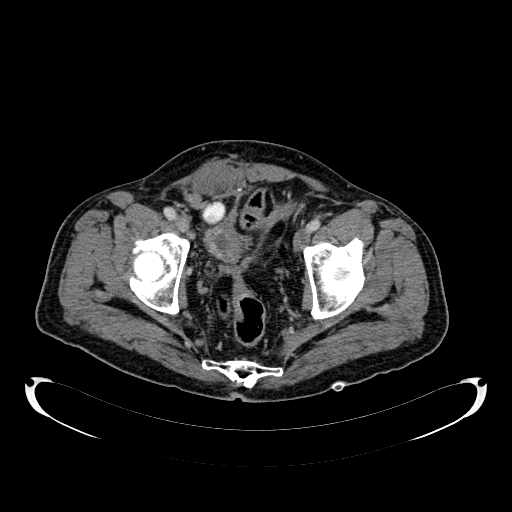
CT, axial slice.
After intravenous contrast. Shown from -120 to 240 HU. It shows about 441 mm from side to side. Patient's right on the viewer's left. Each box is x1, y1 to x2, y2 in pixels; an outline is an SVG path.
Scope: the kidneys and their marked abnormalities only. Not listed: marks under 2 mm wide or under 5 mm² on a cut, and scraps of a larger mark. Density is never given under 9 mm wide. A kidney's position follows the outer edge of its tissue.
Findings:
No kidney is on this slice, which lies roughly 10 cm below the level of the kidneys.